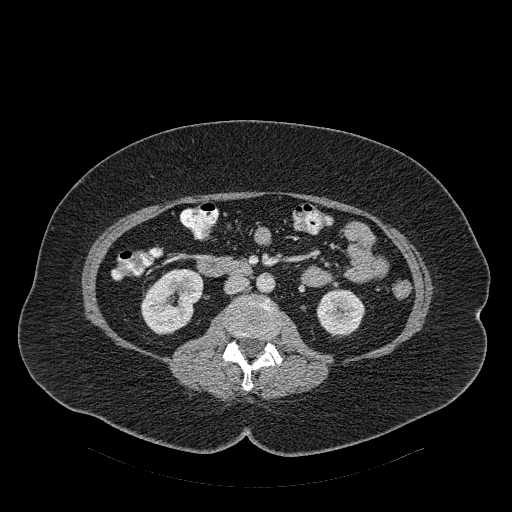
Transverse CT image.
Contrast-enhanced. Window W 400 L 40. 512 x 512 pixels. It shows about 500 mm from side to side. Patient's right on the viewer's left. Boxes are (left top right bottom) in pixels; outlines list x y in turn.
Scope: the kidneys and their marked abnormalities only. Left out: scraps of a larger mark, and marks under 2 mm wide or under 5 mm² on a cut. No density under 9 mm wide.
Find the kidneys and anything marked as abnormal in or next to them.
The right renal parenchyma is at (140 268 205 335). Left kidney tissue: (316 289 367 337); the slice crosses its lower third.
No focal abnormality is marked in either kidney on this image.